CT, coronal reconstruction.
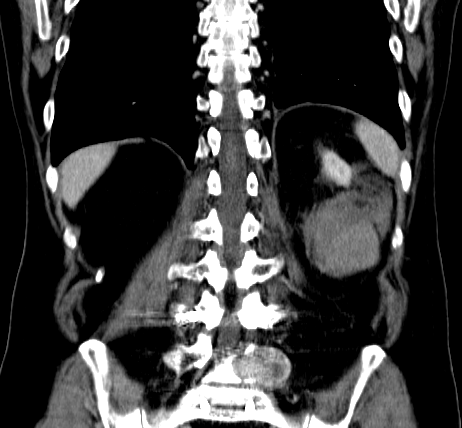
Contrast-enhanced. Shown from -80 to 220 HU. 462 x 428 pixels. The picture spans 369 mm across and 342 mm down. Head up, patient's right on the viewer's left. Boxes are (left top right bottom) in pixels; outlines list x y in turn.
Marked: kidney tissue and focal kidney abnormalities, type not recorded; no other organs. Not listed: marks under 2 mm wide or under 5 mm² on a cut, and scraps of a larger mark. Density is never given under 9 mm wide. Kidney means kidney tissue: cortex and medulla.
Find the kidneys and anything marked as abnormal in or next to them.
The right kidney is not seen on this cut. Left kidney tissue: outline (325 150 334 151 348 165 353 165 351 169 353 171 355 171 353 176 355 183 352 185 360 186 362 190 353 190 349 192 344 192 342 191 342 189 340 187 329 179 325 173 325 170 323 167 323 159 321 157).
The left kidney has a focal abnormality of 88 x 64 mm, outline (354 173 363 175 379 175 385 180 389 185 388 189 392 193 391 211 389 214 389 223 387 229 381 230 379 232 379 257 376 262 372 266 362 269 352 275 338 276 321 269 312 261 309 248 311 248 313 246 308 243 305 238 309 234 306 232 305 222 318 208 329 200 338 197 340 195 337 192 361 189 362 189 356 185 357 183 353 177).
The left kidney has a focal abnormality of 14 x 8 mm, at (350 162 369 172).